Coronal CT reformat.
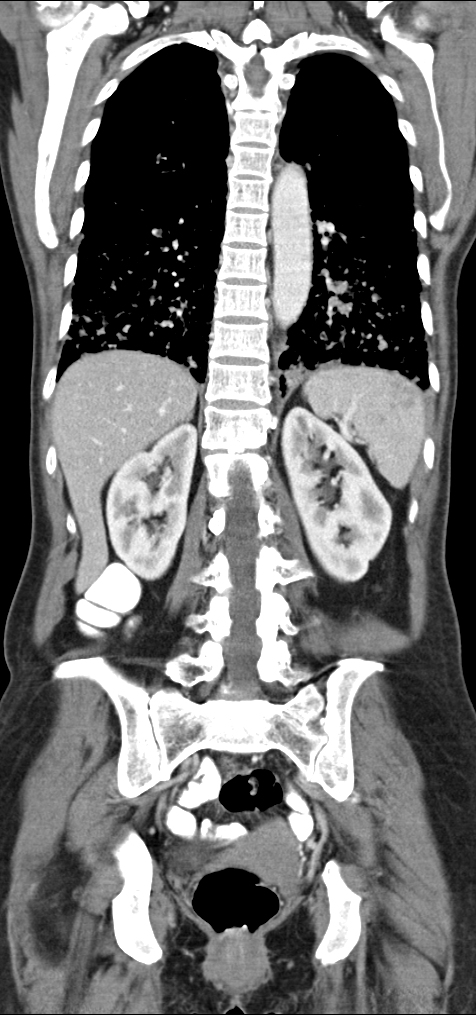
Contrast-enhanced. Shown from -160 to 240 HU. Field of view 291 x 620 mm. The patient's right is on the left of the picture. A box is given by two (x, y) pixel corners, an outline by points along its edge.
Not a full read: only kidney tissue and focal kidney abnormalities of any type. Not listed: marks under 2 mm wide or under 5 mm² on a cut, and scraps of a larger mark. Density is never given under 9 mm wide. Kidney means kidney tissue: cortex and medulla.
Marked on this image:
Right kidney tissue: outline (183, 425) (194, 427) (197, 431) (196, 456) (193, 465) (192, 480) (187, 501) (187, 521) (169, 566) (159, 578) (154, 580) (147, 580) (133, 573) (122, 562) (111, 543) (110, 531) (106, 515) (107, 498) (112, 483) (121, 466) (125, 462) (134, 455) (150, 449) (170, 431). Left kidney tissue: outline (295, 408) (305, 408) (324, 420) (327, 424) (333, 427) (356, 450) (365, 462) (374, 482) (391, 507) (392, 523) (383, 546) (378, 554) (368, 565) (365, 574) (357, 580) (346, 582) (332, 575) (321, 564) (308, 541) (305, 527) (296, 507) (293, 490) (284, 461) (284, 423) (288, 415).
No focal abnormality is recorded in the left kidney on this cut.